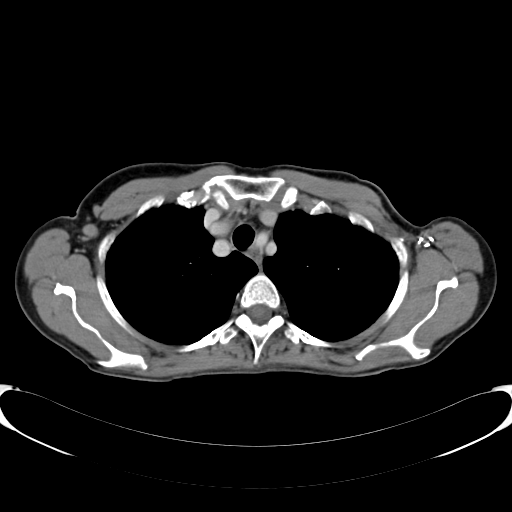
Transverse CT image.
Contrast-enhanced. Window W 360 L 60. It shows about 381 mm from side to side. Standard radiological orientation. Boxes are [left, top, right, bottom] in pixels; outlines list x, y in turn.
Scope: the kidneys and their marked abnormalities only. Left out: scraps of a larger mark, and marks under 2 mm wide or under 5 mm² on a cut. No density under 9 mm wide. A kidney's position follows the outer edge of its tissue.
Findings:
The slice lies above the level of the kidneys, by about 20 cm; no kidney tissue is cut.